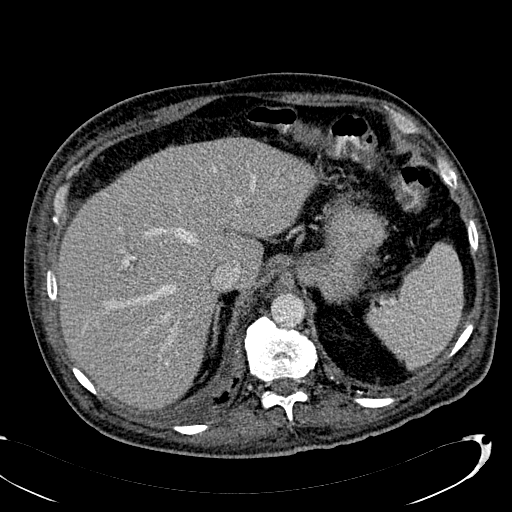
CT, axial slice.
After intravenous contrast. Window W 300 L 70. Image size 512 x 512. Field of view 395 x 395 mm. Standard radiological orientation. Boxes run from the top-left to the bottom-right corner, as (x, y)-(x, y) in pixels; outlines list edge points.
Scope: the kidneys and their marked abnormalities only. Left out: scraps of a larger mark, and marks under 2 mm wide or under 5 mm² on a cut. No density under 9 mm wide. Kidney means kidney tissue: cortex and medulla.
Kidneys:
The slice lies above the level of the kidneys, by less than 3 cm; no kidney tissue is cut.